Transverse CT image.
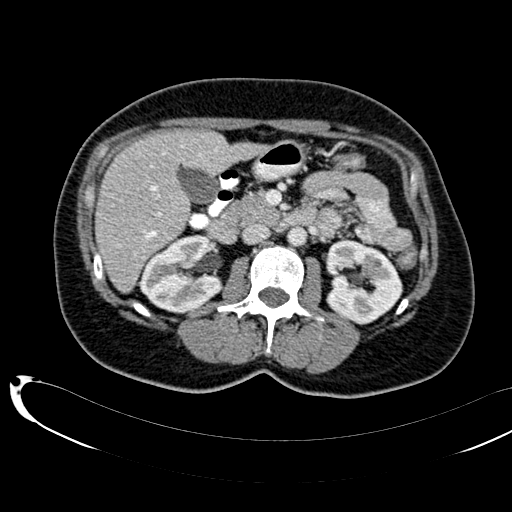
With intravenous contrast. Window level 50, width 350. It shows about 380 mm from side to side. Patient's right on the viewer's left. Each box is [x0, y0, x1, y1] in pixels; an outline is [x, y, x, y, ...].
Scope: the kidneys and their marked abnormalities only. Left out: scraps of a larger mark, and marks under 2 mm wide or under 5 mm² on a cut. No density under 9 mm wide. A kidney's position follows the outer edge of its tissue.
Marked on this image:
The right renal parenchyma is at [139, 235, 223, 315]; the slice crosses its mid portion. Left kidney tissue: [326, 238, 404, 326]; the slice crosses its mid portion.
No focal abnormality is marked in either kidney on this image.